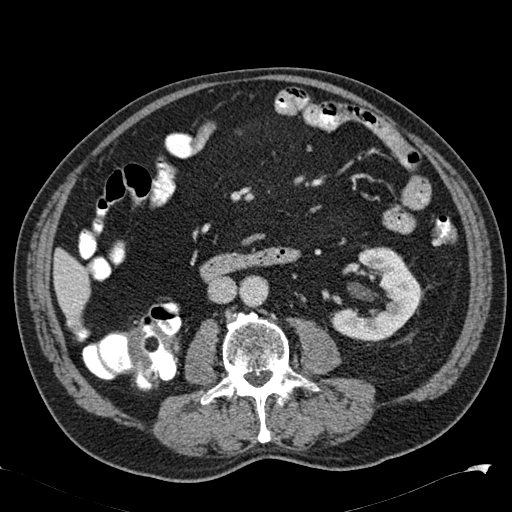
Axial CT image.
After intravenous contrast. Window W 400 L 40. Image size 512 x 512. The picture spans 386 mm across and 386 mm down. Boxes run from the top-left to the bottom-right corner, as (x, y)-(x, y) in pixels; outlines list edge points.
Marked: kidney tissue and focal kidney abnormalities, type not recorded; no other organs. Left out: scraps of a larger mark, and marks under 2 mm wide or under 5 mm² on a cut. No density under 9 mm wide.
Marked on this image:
The right kidney is absent. Left kidney tissue: outline (374, 248) (390, 249) (391, 251) (397, 253) (401, 257) (411, 274) (413, 275) (416, 282) (419, 284) (420, 300) (418, 308) (416, 309) (413, 316) (397, 332) (392, 334) (390, 337) (384, 338) (383, 340) (366, 341) (359, 340) (358, 338) (349, 337) (343, 333) (338, 332) (333, 326) (332, 317) (334, 312) (342, 309) (353, 309) (359, 317) (364, 318) (373, 318) (376, 317) (379, 313) (385, 311) (387, 302) (390, 300) (390, 299) (387, 297) (386, 291) (381, 287) (381, 274) (378, 271) (375, 271) (374, 269) (366, 267) (359, 261) (359, 255) (363, 251) (365, 251) (366, 249), at the level of its interpolar region.